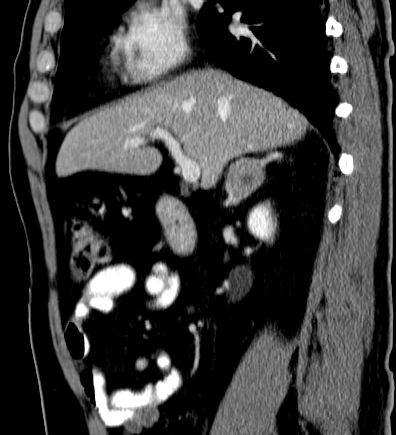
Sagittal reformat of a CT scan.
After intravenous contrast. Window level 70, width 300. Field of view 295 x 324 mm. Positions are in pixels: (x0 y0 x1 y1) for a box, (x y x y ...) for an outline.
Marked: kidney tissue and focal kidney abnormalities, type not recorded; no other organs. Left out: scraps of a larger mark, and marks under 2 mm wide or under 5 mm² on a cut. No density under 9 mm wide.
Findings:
The right renal parenchyma is at (247 203 278 244).